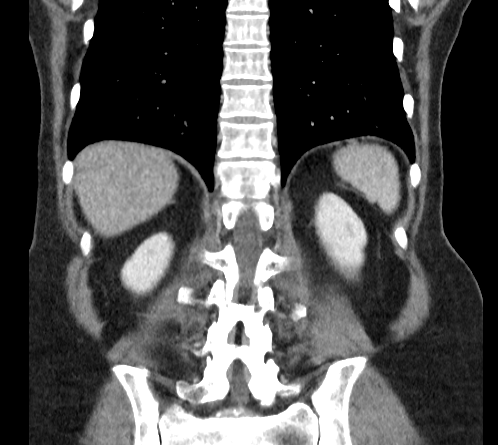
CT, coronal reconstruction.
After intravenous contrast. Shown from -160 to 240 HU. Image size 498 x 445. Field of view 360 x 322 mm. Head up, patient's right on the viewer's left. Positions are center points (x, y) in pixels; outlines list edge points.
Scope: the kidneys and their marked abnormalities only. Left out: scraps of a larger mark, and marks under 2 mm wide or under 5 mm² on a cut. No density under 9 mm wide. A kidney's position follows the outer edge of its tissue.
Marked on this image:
Right kidney tissue: outline (157, 234) (164, 234) (170, 239) (173, 253) (169, 258) (167, 267) (164, 270) (159, 281) (157, 281) (144, 291) (133, 291) (123, 280) (125, 266) (147, 239). Left kidney tissue: outline (328, 193) (340, 197) (348, 205) (363, 225) (366, 243) (363, 248) (362, 260) (358, 264) (350, 265) (339, 262) (337, 259) (330, 255) (325, 248) (324, 240) (322, 238) (319, 228) (316, 225) (316, 221) (317, 210) (320, 206) (323, 197).
No focal abnormality is marked in either kidney on this image.